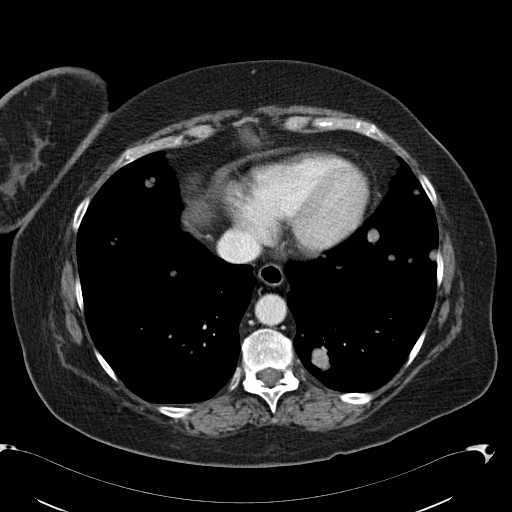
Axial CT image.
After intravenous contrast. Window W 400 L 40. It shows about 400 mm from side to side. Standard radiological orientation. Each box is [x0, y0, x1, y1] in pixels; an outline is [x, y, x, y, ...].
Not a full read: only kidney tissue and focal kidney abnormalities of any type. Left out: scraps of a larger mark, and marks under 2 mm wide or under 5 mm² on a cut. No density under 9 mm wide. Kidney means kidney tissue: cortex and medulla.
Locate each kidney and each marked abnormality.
No kidney is on this slice, which lies roughly 5 cm above the level of the kidneys.